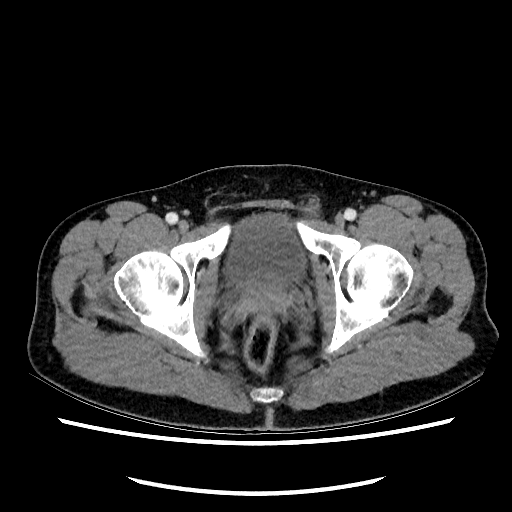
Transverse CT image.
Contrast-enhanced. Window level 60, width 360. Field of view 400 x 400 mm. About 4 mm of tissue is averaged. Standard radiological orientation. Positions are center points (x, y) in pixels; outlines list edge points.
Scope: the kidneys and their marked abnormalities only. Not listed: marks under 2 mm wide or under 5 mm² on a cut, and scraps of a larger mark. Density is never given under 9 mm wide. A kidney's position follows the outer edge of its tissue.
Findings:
This slice is about 19 cm below the level of the kidneys and shows no kidney.